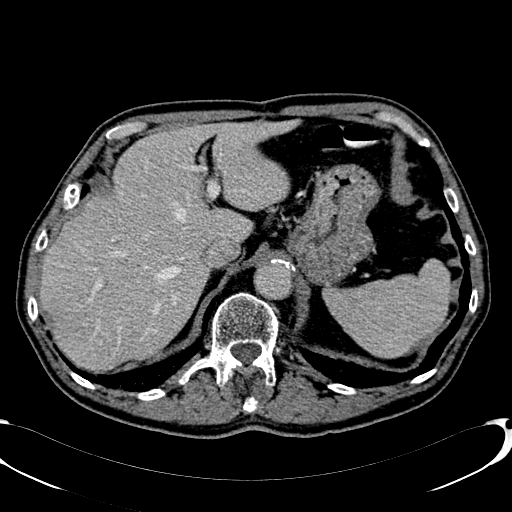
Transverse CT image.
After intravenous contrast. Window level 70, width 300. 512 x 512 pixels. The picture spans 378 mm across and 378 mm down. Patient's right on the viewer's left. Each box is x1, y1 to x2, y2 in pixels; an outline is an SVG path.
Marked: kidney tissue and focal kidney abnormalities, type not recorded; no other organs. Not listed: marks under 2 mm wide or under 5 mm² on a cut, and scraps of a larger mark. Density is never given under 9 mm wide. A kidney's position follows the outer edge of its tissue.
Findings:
This slice is less than 3 cm above the level of the kidneys and shows no kidney.